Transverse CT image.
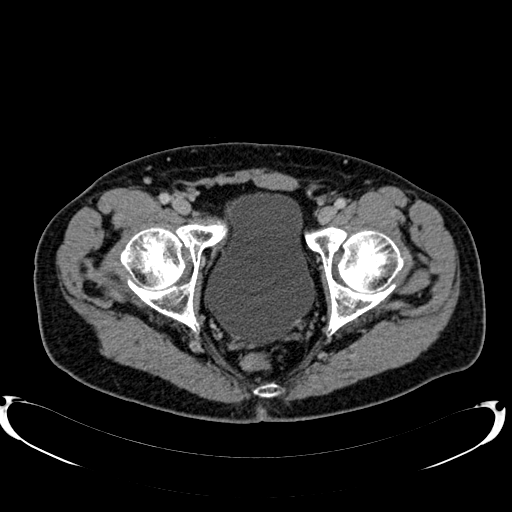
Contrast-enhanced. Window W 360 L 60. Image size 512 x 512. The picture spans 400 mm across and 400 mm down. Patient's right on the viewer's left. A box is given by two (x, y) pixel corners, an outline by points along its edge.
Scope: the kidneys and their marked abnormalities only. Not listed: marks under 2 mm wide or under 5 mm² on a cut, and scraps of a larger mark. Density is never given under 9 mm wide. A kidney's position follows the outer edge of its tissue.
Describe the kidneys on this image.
No kidney is on this slice, which lies roughly 16 cm below the level of the kidneys.